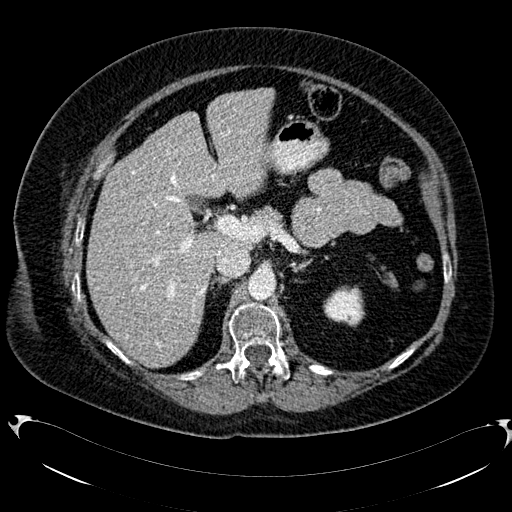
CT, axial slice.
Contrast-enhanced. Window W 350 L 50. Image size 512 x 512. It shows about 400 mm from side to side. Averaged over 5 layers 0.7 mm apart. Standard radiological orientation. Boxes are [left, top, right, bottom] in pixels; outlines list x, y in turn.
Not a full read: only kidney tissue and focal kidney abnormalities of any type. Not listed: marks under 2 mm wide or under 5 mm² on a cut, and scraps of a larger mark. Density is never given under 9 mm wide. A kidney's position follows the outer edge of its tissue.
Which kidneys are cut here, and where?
The right kidney is not seen on this cut. Left kidney [323, 287, 366, 327], cut through its upper third.
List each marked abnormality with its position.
Focal abnormality of the left kidney, at [347, 314, 352, 321]; smaller than 5 mm in this plane.